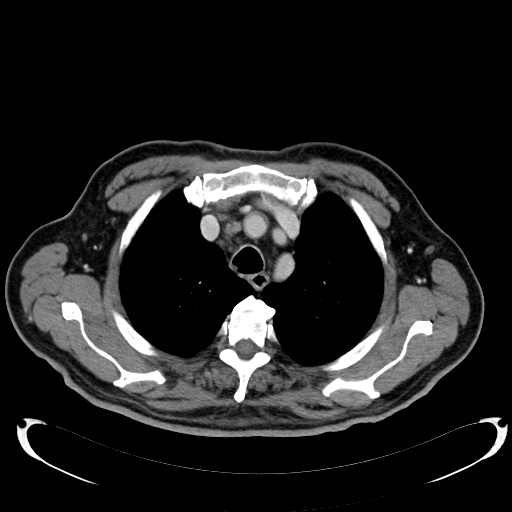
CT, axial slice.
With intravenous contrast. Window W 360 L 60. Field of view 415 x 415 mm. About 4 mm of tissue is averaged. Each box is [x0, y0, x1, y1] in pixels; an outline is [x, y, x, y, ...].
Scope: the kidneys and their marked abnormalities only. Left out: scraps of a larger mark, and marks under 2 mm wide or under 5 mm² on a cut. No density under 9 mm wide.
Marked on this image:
This slice is roughly 26 cm above the level of the kidneys and shows no kidney.